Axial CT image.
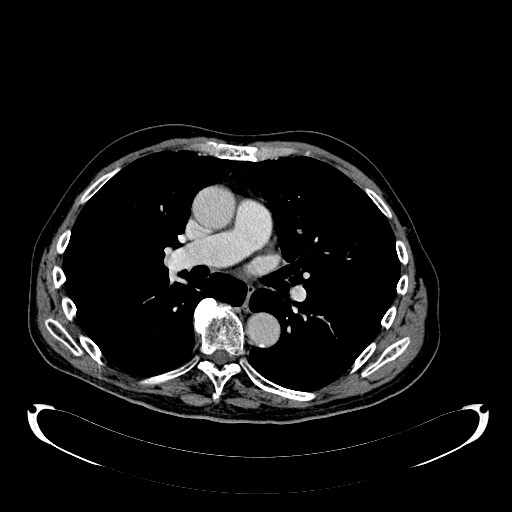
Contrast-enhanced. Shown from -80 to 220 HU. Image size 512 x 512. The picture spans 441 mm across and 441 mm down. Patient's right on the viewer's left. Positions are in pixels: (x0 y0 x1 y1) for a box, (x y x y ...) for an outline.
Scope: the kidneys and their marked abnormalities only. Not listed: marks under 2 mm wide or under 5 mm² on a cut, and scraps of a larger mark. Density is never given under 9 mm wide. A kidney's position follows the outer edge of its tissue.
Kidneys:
The slice lies above the level of the kidneys, by roughly 13 cm; no kidney tissue is cut.